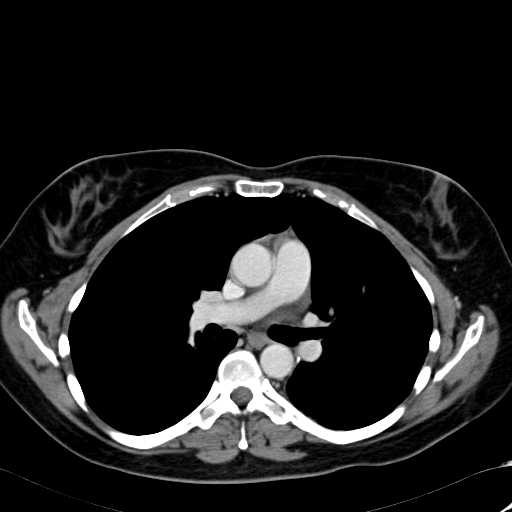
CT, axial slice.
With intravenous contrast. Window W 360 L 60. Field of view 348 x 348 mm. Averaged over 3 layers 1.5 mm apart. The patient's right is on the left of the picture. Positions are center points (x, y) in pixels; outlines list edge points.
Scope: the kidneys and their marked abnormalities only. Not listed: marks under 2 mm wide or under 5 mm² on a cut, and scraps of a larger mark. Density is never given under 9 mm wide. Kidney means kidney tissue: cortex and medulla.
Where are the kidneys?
No kidney is on this slice, which lies roughly 14 cm above the level of the kidneys.
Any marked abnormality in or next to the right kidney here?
No.
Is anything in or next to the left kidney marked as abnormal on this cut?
No.